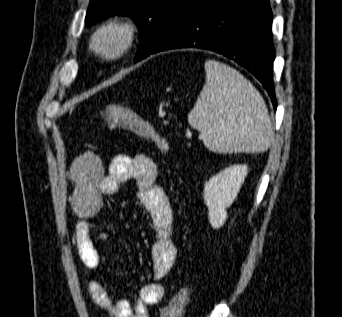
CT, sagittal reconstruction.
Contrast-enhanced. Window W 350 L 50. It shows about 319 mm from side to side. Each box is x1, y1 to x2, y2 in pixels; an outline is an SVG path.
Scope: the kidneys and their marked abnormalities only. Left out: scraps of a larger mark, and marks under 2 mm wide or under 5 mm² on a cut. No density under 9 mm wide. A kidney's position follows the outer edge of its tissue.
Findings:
Left kidney x1=202 y1=164 x2=247 y2=229.
No focal lesion is recorded in the left kidney on this cut.